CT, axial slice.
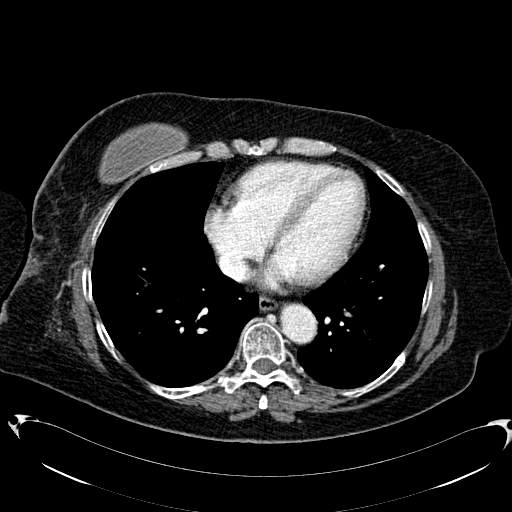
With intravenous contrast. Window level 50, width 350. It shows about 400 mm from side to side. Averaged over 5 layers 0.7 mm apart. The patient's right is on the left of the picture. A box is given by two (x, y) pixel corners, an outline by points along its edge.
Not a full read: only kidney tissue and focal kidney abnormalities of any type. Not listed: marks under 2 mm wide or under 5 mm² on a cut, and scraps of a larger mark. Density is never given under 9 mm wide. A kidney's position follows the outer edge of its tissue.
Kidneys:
This slice is about 9 cm above the level of the kidneys and shows no kidney.